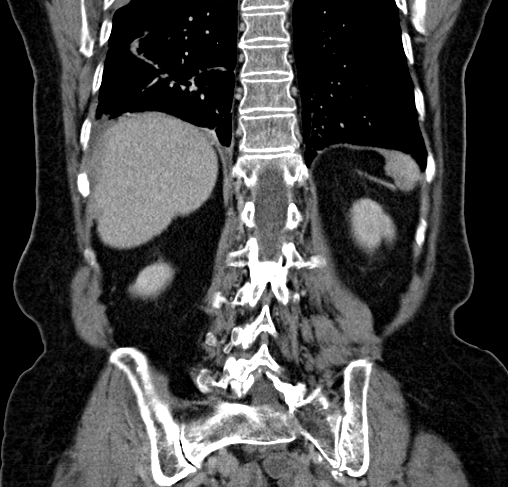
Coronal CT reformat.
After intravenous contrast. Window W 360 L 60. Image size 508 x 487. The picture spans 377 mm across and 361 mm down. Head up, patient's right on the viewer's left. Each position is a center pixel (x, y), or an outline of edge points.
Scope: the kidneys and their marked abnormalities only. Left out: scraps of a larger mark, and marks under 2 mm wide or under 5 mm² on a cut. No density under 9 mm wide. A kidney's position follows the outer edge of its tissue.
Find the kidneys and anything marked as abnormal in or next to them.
Right kidney tissue: outline (164, 262) (173, 272) (171, 276) (173, 281) (165, 287) (164, 291) (157, 293) (144, 294) (138, 290) (132, 289) (137, 282) (139, 273) (142, 272) (147, 267) (153, 265) (160, 265). Left kidney tissue: outline (359, 199) (371, 200) (377, 204) (390, 217) (396, 231) (394, 238) (391, 240) (384, 238) (383, 236) (381, 239) (380, 244) (376, 250) (364, 249) (360, 246) (355, 237) (354, 223) (350, 219) (350, 209) (354, 203).
No focal abnormality is marked in either kidney on this image.